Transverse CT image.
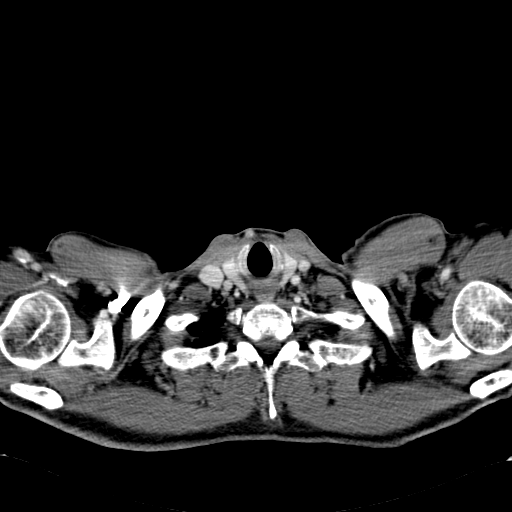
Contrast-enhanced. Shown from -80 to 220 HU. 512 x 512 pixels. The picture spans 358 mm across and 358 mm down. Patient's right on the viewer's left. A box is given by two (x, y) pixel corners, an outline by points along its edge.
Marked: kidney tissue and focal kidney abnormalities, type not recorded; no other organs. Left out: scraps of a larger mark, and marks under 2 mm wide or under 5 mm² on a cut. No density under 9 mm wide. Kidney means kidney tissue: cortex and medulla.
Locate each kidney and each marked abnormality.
No kidney is on this slice, which lies roughly 27 cm above the level of the kidney.